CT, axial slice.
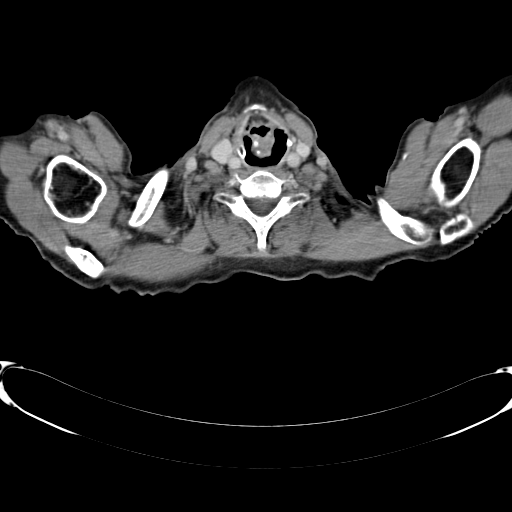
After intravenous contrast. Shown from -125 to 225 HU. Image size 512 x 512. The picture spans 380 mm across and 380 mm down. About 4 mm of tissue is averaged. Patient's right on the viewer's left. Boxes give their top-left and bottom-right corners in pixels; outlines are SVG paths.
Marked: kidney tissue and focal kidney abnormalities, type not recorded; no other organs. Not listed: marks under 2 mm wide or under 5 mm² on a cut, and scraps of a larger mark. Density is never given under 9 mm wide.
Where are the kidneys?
The slice lies above the level of the kidneys, by roughly 24 cm; no kidney tissue is cut.
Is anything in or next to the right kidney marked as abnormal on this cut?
No.
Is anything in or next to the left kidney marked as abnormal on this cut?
No.